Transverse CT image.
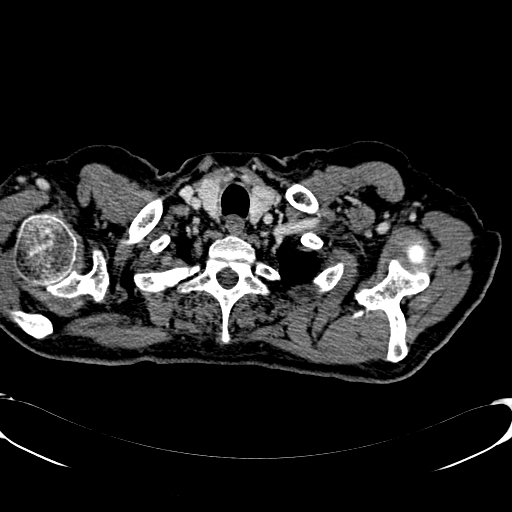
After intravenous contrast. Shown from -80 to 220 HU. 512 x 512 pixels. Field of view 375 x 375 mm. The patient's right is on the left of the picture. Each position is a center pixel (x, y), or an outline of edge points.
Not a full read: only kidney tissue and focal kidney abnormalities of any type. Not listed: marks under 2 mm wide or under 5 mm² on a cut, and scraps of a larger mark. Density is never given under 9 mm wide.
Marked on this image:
This slice is roughly 27 cm above the level of the kidneys and shows no kidney.